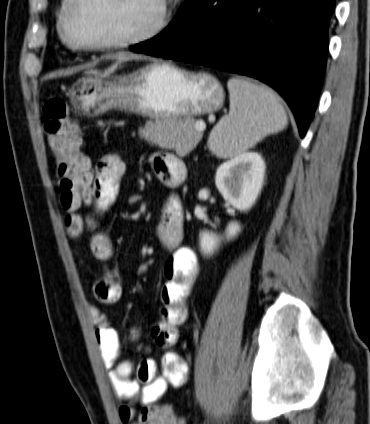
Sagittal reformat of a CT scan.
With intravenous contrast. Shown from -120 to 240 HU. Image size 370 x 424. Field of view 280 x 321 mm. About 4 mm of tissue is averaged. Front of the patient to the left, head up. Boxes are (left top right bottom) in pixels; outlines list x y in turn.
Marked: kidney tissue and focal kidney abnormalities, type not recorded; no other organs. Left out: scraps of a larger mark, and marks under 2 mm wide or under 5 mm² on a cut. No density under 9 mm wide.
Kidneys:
Left kidney tissue: in three parts, outline (204 231 213 232 221 238 219 241 218 247 216 250 210 255 205 255 201 249 200 238 202 232), outline (250 152 258 153 264 161 264 182 259 193 259 196 251 208 245 211 239 211 223 198 215 184 215 177 218 168 224 162 239 155) and (224 221 242 240).